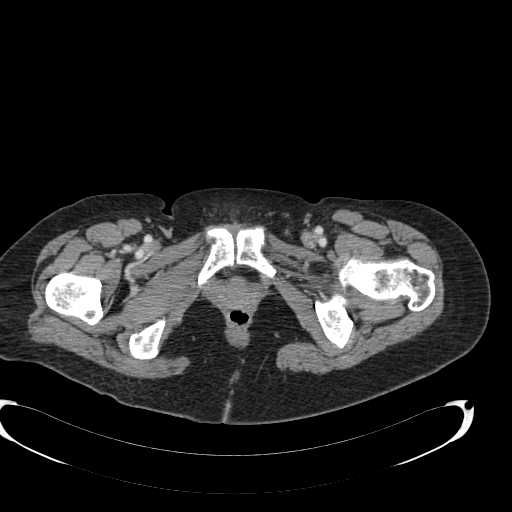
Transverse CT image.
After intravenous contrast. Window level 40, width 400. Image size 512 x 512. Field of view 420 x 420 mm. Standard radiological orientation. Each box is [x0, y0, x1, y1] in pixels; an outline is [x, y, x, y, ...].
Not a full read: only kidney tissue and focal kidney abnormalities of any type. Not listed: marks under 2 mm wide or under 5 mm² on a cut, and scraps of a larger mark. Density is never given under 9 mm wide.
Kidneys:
This slice is about 22 cm below the level of the kidneys and shows no kidney.